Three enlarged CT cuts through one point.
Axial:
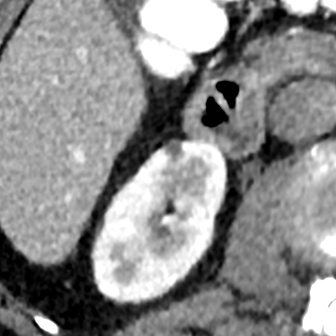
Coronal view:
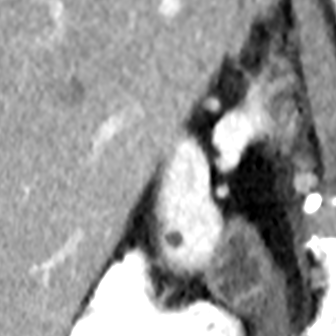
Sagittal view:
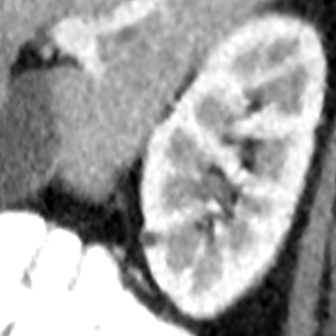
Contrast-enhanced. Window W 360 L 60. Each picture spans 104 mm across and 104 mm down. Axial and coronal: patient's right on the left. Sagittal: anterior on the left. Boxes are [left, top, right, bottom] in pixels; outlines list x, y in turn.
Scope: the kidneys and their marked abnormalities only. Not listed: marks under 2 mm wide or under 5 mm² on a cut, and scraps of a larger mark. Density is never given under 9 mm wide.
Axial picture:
Right kidney tissue: outline [186, 140, 213, 140, 220, 148, 226, 165, 226, 188, 223, 191, 223, 200, 220, 207, 214, 215, 213, 232, 210, 235, 207, 247, 199, 259, 194, 262, 187, 274, 175, 283, 172, 288, 166, 290, 163, 295, 147, 298, 144, 301, 116, 301, 112, 297, 103, 295, 98, 290, 94, 277, 94, 245, 109, 205, 114, 202, 114, 198, 120, 192, 123, 185, 131, 179, 132, 175, 158, 149, 164, 149, 173, 161, 184, 154, 183, 142].
0.7 x 0.7 cm focal abnormality of the right kidney, anterior part, at [161, 138, 186, 163].
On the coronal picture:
Right kidney tissue: outline [180, 135, 187, 135, 193, 138, 207, 158, 210, 195, 220, 212, 221, 222, 220, 241, 213, 259, 205, 270, 189, 276, 175, 273, 166, 263, 163, 249, 159, 244, 160, 238, 156, 218, 158, 187, 162, 179, 167, 150, 174, 138].
Focal abnormality of the right kidney, lower pole, 0.6 x 0.6 cm, at [162, 227, 186, 250].
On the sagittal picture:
Right kidney tissue: outline [263, 16, 287, 16, 297, 19, 317, 35, 322, 46, 324, 53, 324, 92, 309, 170, 290, 223, 267, 269, 221, 312, 210, 318, 193, 319, 182, 314, 163, 295, 155, 283, 148, 266, 145, 250, 156, 244, 159, 234, 145, 228, 141, 189, 144, 181, 147, 149, 151, 137, 161, 124, 173, 114, 181, 102, 183, 95, 196, 78, 204, 59, 212, 47, 228, 32, 243, 25, 250, 19].
Focal abnormality of the right kidney, anterior lower pole, 0.6 x 0.6 cm, at [138, 228, 161, 250].
Axial [161, 138, 186, 163], coronal [162, 227, 186, 250] and sagittal [138, 228, 161, 250] show the same focal abnormality: right kidney, anterior lower pole, 7 x 7 x 6 mm (transverse x AP x craniocaudal).